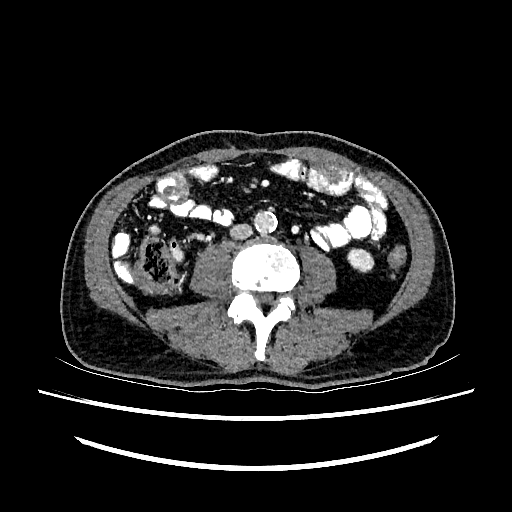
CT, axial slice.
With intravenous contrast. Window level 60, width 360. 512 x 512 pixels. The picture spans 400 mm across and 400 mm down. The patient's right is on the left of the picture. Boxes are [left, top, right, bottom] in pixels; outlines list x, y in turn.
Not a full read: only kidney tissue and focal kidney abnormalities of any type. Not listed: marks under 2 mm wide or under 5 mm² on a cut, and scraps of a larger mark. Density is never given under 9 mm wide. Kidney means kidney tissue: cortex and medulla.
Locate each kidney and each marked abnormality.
No right kidney on this image. Left kidney tissue: outline [355, 248, 363, 248, 367, 250, 375, 259, 374, 269, 371, 272, 360, 273, 356, 271, 347, 261, 346, 258, 347, 252], cut through its lower pole.
No focal abnormality is marked in the left kidney on this image.